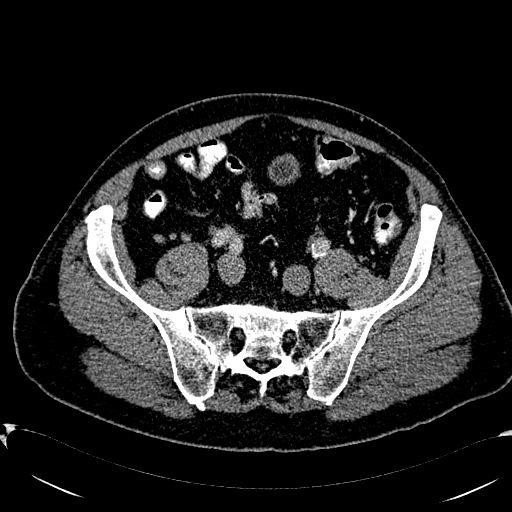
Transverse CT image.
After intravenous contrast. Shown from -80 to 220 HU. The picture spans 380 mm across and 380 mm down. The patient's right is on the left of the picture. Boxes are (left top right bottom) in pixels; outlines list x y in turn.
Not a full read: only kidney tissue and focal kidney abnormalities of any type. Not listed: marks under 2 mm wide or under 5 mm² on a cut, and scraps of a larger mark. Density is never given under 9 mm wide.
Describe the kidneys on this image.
This slice is about 9 cm below the level of the kidney and shows no kidney.